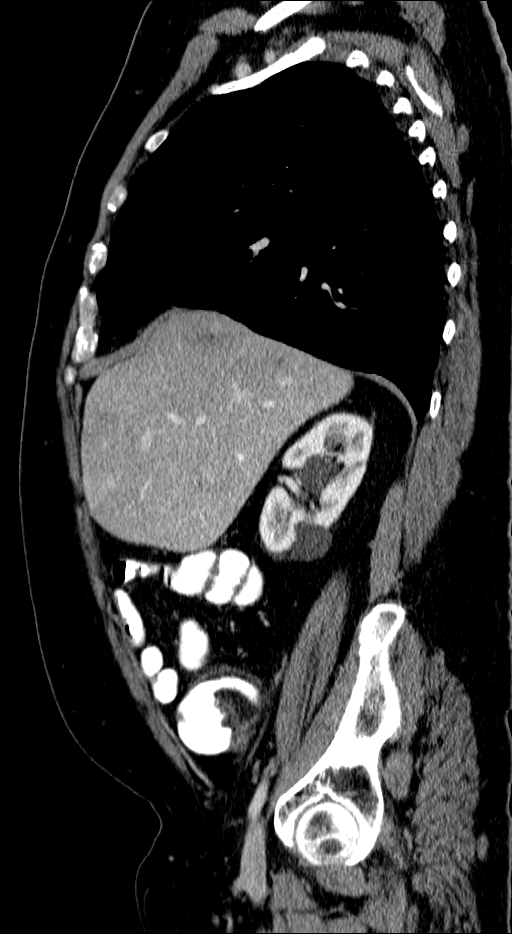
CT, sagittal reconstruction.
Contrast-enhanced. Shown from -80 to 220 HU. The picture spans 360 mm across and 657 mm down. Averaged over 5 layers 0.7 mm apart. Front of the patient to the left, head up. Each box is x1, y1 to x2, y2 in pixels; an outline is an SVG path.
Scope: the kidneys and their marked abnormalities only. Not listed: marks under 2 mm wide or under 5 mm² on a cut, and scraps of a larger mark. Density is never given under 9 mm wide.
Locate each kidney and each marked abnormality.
Right kidney tissue: outline M335 412L354 413L371 425L373 439L368 459L365 463L360 461H357L355 463L356 466H366L363 479L342 513L331 525L330 530L321 525L301 520L295 526V541L292 543L290 550L288 552L291 558L281 559L275 557L267 551L259 530L260 517L270 492L273 488L282 486L286 490L291 500V509L293 511H299L302 514H307L311 510H317L320 507V498L323 490L344 466L342 454L345 449L341 444L331 446L323 454L313 457L302 467L299 468L285 467L283 464L284 455L289 448L307 433L311 428L325 417Z.
- The right kidney has a lesion of 3.3 x 2.9 cm, lower third, at x1=287 y1=520 x2=333 y2=562; attenuation near 10 HU, close to water in density.
- Lesion of the right kidney, posterior part, 0.8 x 0.5 cm, at x1=353 y1=459 x2=366 y2=468.